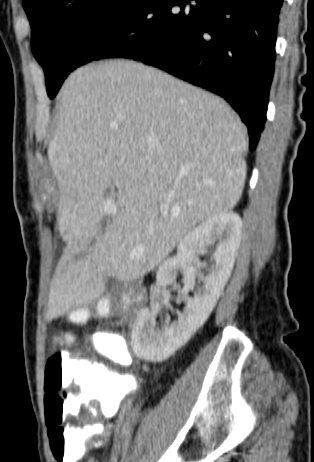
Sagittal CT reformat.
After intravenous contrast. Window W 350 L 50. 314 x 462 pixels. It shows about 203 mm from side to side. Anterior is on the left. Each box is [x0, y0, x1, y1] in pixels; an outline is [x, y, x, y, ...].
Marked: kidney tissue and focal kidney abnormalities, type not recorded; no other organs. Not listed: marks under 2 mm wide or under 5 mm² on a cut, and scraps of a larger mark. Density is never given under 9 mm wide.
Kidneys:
Right kidney tissue: [127, 209, 244, 364].